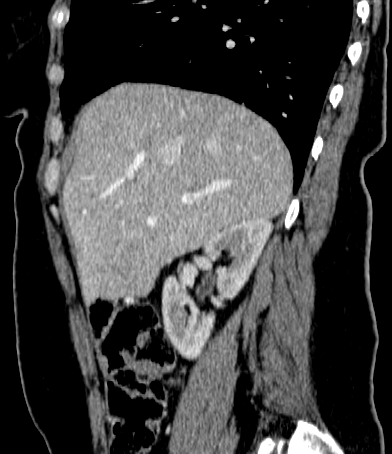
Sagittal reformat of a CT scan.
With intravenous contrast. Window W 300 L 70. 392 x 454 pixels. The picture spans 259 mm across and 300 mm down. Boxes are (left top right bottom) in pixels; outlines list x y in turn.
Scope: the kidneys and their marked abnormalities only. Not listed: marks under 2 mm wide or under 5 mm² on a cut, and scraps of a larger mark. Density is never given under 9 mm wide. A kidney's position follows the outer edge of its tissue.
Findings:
Right kidney tissue: in two parts, outline (171 275 176 275 179 278 178 280 182 284 181 290 184 294 183 297 186 307 186 313 188 316 190 316 192 314 207 314 212 311 215 314 214 322 211 326 211 332 201 349 197 359 186 359 179 354 172 347 166 336 162 318 162 291 163 285) and outline (257 218 263 218 265 220 271 221 273 223 273 231 267 240 263 252 259 256 252 273 243 289 238 295 225 299 219 291 219 277 221 273 230 268 232 258 236 254 236 253 232 250 224 250 221 254 208 254 204 251 204 246 209 242 212 236 221 232 226 227 238 225 240 223 245 223 249 220 255 220).
No focal abnormality is marked in the right kidney on this image.